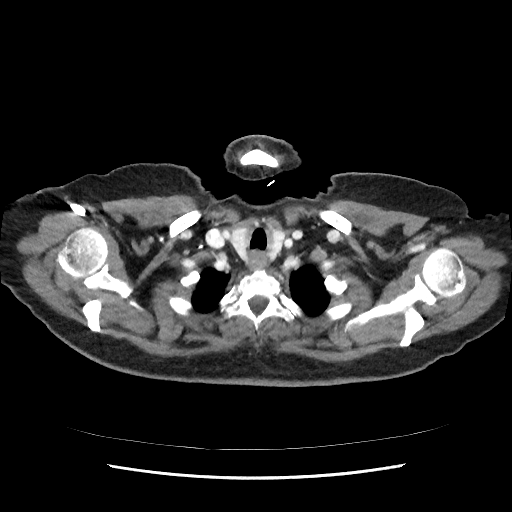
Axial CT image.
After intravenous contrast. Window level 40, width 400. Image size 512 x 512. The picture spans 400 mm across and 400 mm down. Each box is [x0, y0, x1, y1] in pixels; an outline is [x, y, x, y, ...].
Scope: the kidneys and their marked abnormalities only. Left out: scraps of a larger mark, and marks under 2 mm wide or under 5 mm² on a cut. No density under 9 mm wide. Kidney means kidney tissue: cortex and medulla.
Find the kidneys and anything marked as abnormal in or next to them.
This slice is roughly 21 cm above the level of the kidneys and shows no kidney.